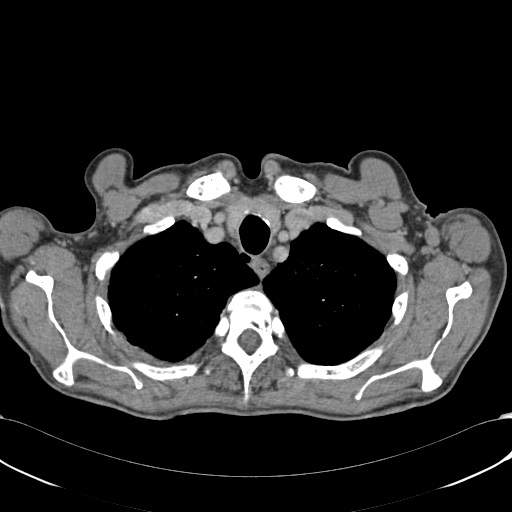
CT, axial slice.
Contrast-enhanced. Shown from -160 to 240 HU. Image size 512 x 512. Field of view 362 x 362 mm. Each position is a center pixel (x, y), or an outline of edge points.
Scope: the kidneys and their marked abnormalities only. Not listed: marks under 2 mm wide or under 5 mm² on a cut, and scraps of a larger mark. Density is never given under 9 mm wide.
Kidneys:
The slice lies above the level of the kidneys, by roughly 26 cm; no kidney tissue is cut.